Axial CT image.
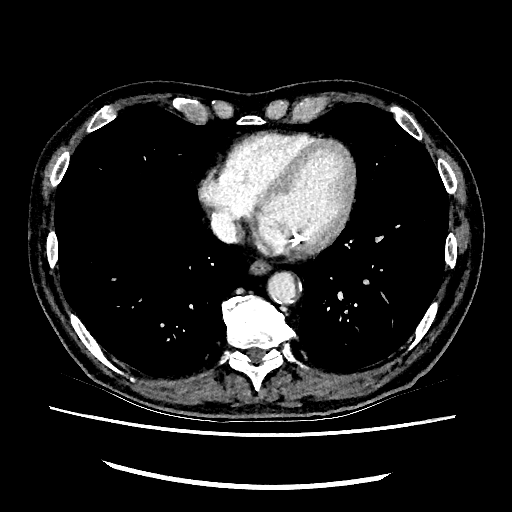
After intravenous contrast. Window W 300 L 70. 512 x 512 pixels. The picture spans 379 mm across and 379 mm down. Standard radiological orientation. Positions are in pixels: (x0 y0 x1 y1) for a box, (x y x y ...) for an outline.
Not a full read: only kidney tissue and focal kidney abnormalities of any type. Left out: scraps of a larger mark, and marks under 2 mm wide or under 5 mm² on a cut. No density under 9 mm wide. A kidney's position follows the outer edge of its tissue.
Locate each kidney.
The slice lies above the level of the kidneys, by roughly 9 cm; no kidney tissue is cut.
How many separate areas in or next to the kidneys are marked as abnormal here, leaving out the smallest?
None.